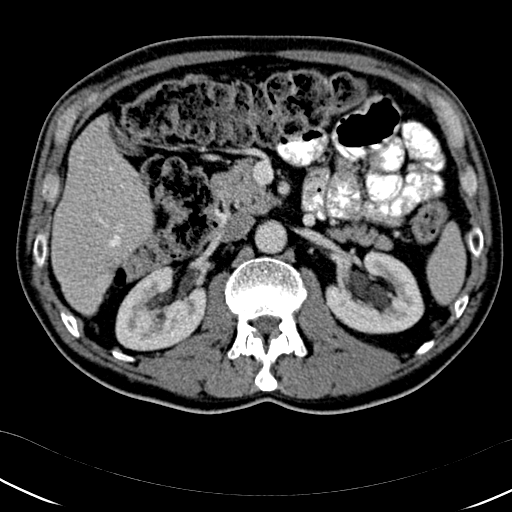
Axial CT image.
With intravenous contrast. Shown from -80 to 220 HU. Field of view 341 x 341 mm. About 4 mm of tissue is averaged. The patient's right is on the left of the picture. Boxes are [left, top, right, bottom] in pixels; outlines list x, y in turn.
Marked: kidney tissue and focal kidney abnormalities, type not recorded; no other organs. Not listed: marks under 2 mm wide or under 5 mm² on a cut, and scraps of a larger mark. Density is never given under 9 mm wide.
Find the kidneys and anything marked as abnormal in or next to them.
Right kidney tissue: outline [165, 267, 171, 269, 171, 271, 173, 272, 173, 276, 171, 277, 171, 287, 165, 293, 159, 294, 147, 305, 154, 311, 158, 311, 158, 316, 160, 318, 163, 318, 165, 316, 165, 309, 169, 308, 173, 303, 182, 302, 186, 297, 190, 296, 194, 292, 195, 288, 203, 287, 206, 290, 206, 308, 204, 309, 204, 314, 201, 318, 200, 323, 188, 338, 183, 339, 177, 344, 171, 345, 170, 347, 162, 348, 161, 350, 141, 351, 131, 350, 130, 348, 123, 347, 118, 341, 116, 335, 117, 314, 120, 306, 122, 305, 123, 300, 126, 298, 126, 296, 131, 292, 132, 288, 138, 282, 142, 281, 144, 278, 151, 275, 155, 270, 164, 269], cut through its interpolar region. Left kidney tissue: outline [370, 253, 381, 253, 396, 259, 411, 272, 416, 281, 422, 299, 422, 314, 419, 320, 407, 330, 393, 333, 361, 332, 350, 328, 340, 321, 334, 315, 328, 304, 328, 289, 333, 285, 344, 289, 348, 294, 358, 297, 360, 299, 363, 299, 365, 297, 367, 293, 367, 288, 371, 284, 377, 284, 387, 288, 392, 293, 395, 290, 394, 288, 388, 282, 380, 278, 372, 278, 366, 272, 365, 260], at the level of its interpolar region.
No focal abnormality is marked in either kidney on this image.